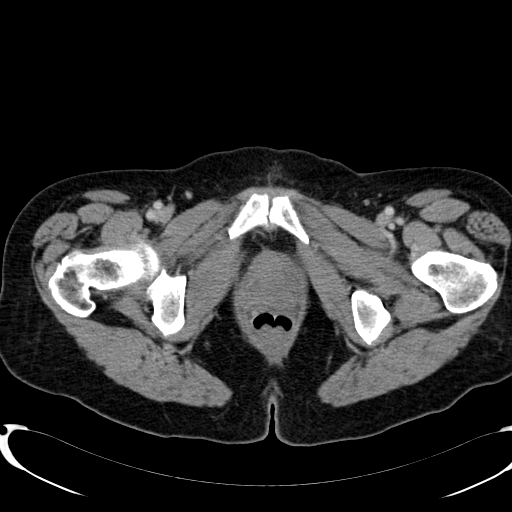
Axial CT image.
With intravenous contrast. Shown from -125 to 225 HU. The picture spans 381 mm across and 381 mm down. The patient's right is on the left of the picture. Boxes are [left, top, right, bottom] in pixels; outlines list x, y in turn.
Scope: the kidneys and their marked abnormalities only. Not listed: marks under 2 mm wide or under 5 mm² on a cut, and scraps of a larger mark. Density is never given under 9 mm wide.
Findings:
This slice is roughly 18 cm below the level of the kidneys and shows no kidney.